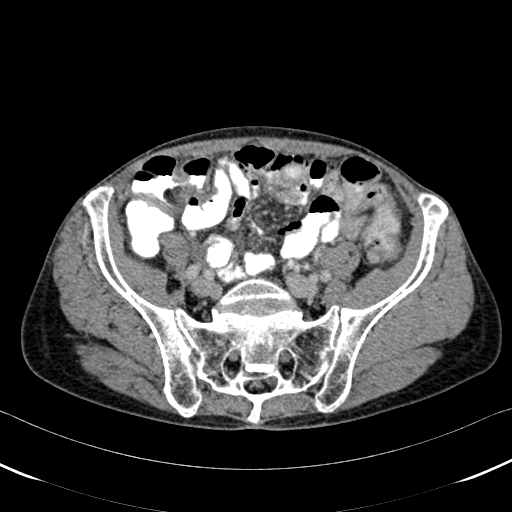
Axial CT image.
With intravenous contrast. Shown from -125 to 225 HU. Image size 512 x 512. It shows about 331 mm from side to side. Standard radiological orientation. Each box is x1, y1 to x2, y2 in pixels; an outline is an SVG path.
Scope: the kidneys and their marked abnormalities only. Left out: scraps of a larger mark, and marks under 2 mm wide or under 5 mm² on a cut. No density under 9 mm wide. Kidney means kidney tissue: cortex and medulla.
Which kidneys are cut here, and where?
No kidney is on this slice, which lies less than 3 cm below the level of the kidneys.
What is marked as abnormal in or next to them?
None.